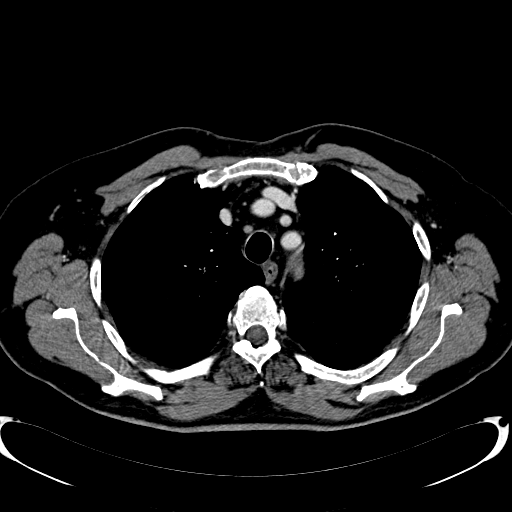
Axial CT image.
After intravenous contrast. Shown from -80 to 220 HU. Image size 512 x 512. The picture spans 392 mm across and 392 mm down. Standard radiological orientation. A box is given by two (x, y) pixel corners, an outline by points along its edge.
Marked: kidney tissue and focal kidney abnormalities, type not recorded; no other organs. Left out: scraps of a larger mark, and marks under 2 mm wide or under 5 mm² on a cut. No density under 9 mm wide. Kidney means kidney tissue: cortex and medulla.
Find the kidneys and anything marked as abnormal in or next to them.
This slice is about 21 cm above the level of the kidneys and shows no kidney.